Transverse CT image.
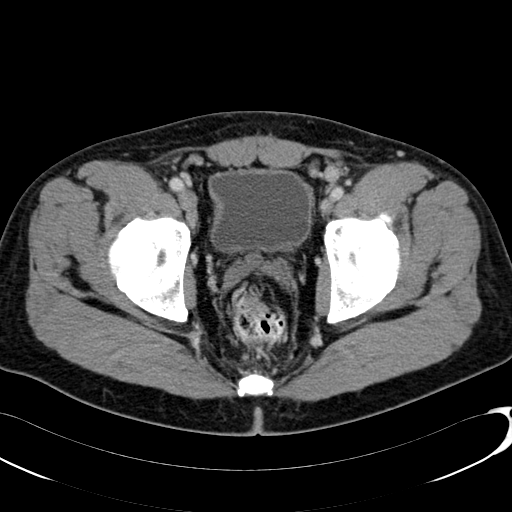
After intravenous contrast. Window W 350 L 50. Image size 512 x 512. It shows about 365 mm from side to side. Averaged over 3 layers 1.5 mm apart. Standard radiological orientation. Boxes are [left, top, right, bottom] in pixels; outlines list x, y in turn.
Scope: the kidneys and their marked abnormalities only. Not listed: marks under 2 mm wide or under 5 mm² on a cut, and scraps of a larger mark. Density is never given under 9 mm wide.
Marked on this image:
This slice is about 18 cm below the level of the kidneys and shows no kidney.